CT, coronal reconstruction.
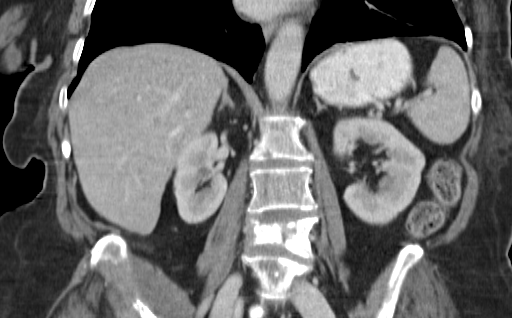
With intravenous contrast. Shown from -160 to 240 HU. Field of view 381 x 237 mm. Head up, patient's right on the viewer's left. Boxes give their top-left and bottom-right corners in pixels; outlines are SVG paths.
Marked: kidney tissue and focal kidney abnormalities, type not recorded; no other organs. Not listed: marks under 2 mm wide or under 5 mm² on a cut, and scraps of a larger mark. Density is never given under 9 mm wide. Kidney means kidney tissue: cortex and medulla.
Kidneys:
Right kidney x1=172 y1=131 x2=229 y2=226. Left kidney tissue: x1=332 y1=117 x2=427 y2=226.
- Focal abnormality of the right kidney, at x1=172 y1=187 x2=177 y2=192; smaller than 5 mm in this plane.
No focal abnormality is recorded in the left kidney on this cut.